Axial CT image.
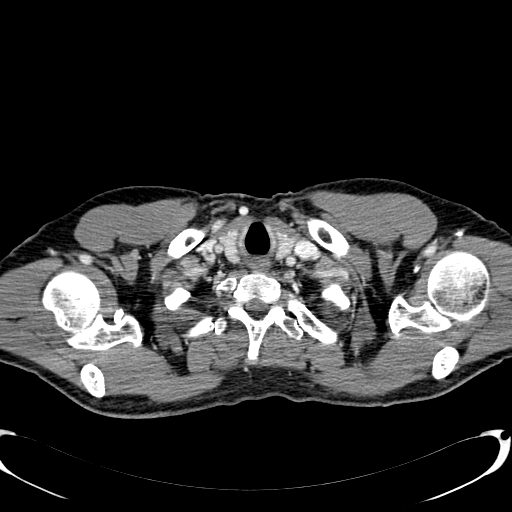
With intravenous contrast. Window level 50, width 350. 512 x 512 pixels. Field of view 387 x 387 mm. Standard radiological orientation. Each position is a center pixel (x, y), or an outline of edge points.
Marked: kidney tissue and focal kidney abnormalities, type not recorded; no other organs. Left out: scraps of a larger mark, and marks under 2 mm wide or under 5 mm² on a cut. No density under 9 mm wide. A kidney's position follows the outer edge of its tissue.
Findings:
No kidney is on this slice, which lies roughly 24 cm above the level of the kidney.